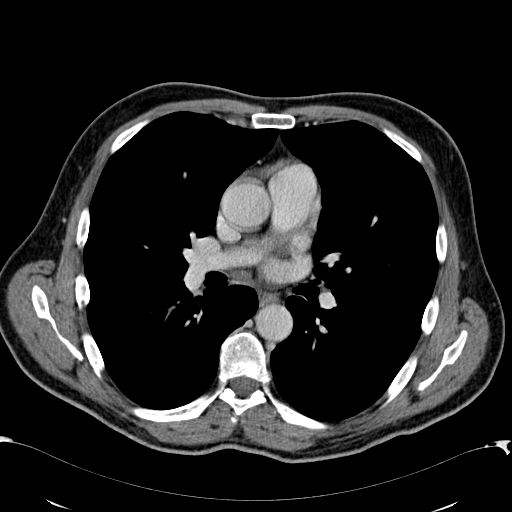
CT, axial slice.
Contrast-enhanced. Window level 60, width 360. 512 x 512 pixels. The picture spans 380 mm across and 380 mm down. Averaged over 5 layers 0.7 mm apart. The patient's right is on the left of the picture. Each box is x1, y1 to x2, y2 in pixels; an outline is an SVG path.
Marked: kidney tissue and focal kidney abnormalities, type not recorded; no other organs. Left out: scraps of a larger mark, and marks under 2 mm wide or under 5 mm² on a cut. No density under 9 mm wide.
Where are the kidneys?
The slice lies above the level of the kidneys, by about 12 cm; no kidney tissue is cut.
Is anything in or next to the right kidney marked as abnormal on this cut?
No.
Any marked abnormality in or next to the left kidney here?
No.